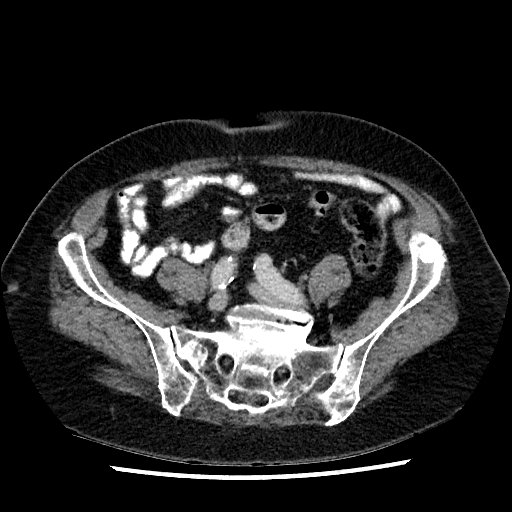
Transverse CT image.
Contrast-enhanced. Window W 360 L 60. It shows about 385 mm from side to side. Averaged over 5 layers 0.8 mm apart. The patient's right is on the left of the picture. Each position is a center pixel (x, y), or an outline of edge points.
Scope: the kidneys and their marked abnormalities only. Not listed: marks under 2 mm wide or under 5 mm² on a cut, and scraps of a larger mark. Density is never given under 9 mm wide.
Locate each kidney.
The slice lies below the level of the kidneys, by roughly 7 cm; no kidney tissue is cut.
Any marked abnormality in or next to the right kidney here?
No.
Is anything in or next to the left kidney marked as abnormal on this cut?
No.